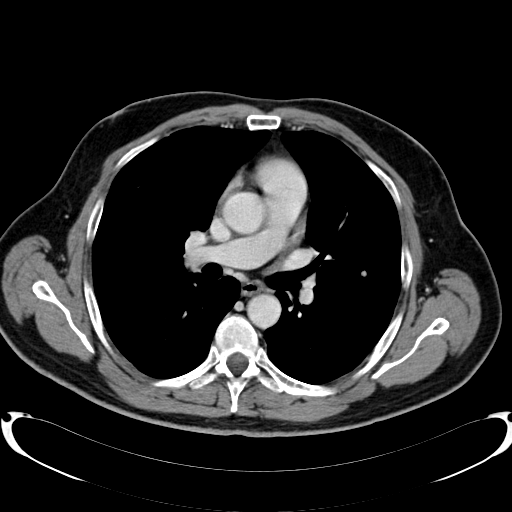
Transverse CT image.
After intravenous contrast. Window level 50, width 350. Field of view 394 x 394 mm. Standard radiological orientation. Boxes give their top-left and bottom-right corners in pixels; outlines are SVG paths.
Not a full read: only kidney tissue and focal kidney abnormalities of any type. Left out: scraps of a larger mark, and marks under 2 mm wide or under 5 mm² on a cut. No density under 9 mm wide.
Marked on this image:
No kidney is on this slice, which lies roughly 14 cm above the level of the kidneys.